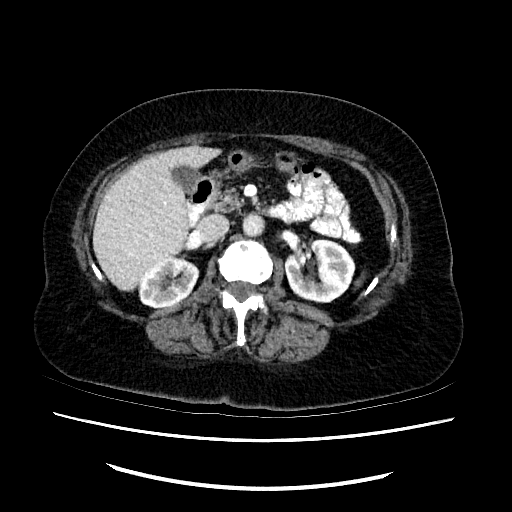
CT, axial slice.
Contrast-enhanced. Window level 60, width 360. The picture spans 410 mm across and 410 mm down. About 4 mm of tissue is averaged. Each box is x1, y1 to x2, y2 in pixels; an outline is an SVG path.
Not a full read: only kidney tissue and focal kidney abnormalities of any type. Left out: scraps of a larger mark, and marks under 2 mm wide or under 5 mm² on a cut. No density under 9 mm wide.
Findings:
The right renal parenchyma is at x1=138 y1=256 x2=201 y2=310; the slice crosses its upper third. The left renal parenchyma is at x1=283 y1=238 x2=356 y2=305, at the level of its middle third.
No focal lesion is recorded in either kidney on this cut.